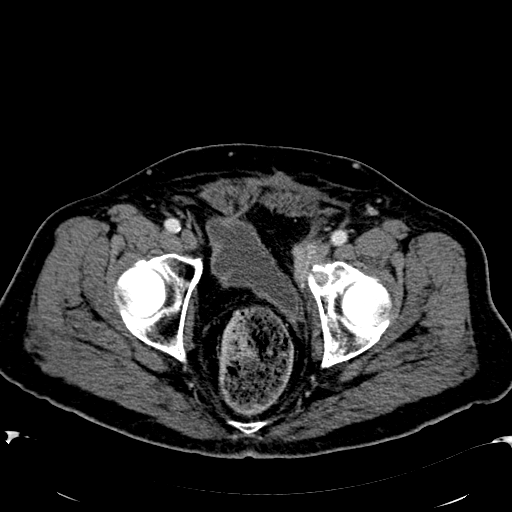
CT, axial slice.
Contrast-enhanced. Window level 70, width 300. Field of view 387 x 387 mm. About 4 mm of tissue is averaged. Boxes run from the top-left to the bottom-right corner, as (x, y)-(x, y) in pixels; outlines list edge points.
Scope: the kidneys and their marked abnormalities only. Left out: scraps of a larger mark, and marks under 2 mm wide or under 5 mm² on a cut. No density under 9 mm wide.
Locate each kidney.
This slice is about 17 cm below the level of the kidneys and shows no kidney.
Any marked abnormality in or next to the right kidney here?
No.
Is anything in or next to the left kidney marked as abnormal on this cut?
No.